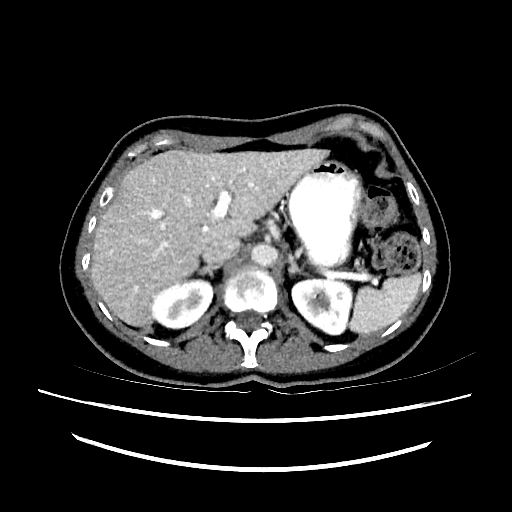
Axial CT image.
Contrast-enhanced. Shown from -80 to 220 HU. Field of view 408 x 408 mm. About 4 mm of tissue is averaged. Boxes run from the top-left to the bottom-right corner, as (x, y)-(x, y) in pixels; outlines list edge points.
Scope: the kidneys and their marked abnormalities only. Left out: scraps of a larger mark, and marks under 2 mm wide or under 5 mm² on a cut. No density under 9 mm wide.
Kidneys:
Right kidney tissue: outline (189, 281) (207, 282) (213, 288) (212, 303) (210, 303) (210, 306) (204, 315) (198, 321) (190, 326) (181, 329) (166, 328) (161, 325) (156, 319) (153, 314) (152, 304) (155, 299) (163, 292); the slice crosses its upper pole. Left kidney tissue: outline (307, 280) (343, 282) (347, 284) (352, 290) (353, 299) (347, 324) (344, 331) (340, 334) (331, 335) (324, 332) (303, 317) (295, 307) (295, 304) (293, 303) (291, 297) (291, 291) (297, 284); the slice crosses its upper pole.
No focal abnormality is marked in either kidney on this image.